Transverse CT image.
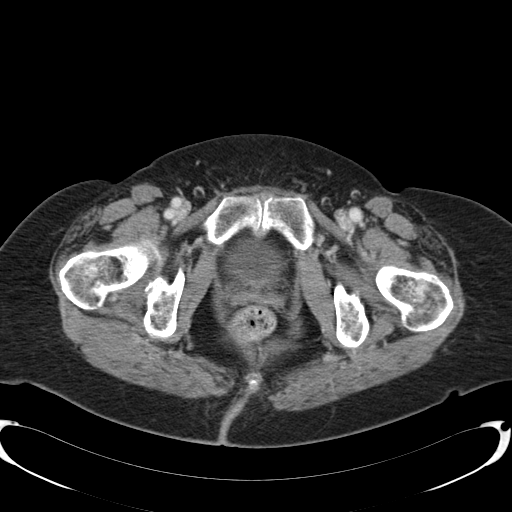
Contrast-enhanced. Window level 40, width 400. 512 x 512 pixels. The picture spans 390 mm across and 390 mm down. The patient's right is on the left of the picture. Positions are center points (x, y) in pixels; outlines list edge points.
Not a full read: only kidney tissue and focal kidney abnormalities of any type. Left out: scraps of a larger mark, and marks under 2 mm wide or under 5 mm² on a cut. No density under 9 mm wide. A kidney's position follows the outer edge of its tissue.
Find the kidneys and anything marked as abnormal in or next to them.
The slice lies below the level of the kidney, by about 18 cm; no kidney tissue is cut.